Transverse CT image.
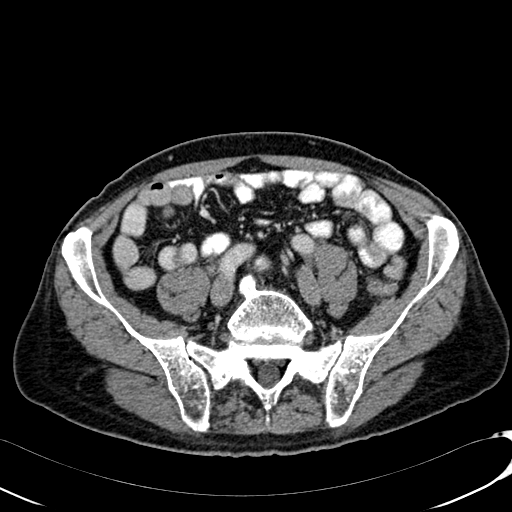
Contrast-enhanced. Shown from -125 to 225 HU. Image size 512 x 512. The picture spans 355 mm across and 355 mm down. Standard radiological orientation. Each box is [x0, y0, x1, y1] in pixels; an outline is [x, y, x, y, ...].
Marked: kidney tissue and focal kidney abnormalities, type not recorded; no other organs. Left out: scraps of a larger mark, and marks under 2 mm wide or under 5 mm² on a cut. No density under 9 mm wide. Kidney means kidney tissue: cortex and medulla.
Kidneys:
The slice lies below the level of the kidneys, by roughly 6 cm; no kidney tissue is cut.